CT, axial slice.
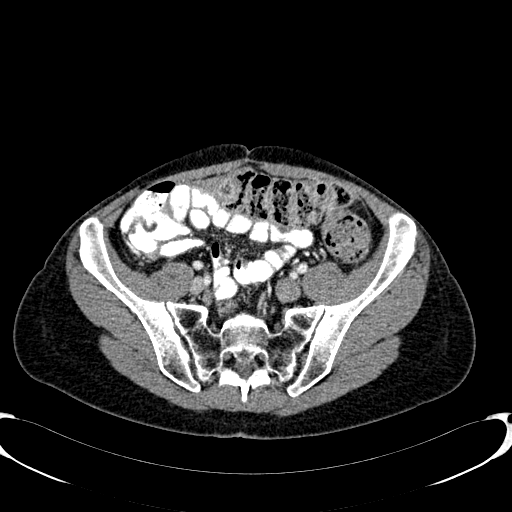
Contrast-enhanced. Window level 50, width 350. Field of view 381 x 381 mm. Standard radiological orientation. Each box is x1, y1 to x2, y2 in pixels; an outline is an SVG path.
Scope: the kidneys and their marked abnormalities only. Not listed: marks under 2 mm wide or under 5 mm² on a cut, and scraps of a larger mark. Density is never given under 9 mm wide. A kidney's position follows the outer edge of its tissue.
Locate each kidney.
This slice is roughly 9 cm below the level of the kidneys and shows no kidney.
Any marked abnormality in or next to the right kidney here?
No.
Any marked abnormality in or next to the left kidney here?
No.